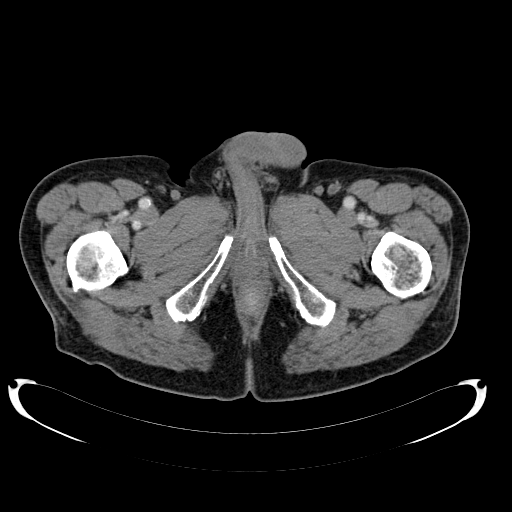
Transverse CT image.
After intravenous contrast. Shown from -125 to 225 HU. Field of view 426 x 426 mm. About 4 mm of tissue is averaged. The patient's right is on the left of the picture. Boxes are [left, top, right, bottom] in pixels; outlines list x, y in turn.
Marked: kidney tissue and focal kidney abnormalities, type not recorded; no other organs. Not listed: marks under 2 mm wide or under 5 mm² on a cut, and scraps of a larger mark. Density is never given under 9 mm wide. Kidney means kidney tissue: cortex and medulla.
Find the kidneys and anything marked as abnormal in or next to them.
No kidney is on this slice, which lies about 22 cm below the level of the kidneys.